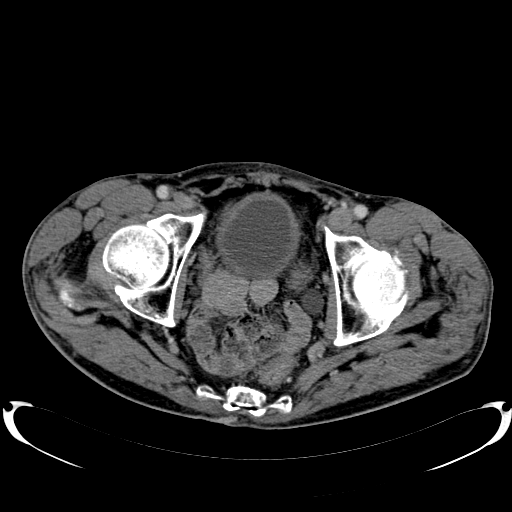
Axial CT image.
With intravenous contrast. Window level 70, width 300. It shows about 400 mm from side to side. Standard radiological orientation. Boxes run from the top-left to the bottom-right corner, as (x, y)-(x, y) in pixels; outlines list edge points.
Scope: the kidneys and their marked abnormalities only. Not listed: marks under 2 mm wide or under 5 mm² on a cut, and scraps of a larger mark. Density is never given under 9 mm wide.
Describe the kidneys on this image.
This slice is about 13 cm below the level of the kidneys and shows no kidney.